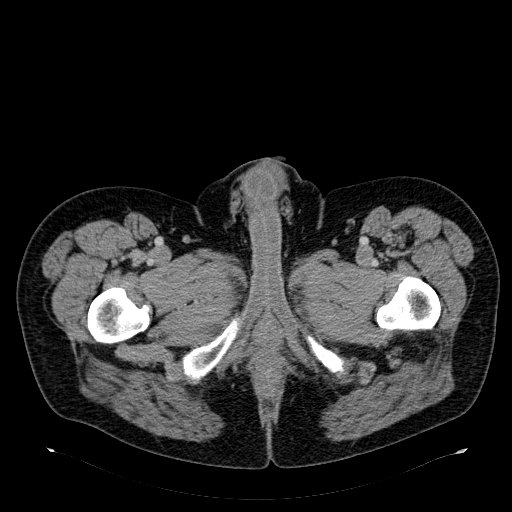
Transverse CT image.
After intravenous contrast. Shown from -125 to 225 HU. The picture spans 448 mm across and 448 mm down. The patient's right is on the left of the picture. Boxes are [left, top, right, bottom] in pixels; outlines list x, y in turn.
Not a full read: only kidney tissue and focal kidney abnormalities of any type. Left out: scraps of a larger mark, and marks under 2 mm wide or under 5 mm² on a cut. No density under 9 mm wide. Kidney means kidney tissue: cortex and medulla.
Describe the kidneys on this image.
No kidney is on this slice, which lies about 28 cm below the level of the kidneys.